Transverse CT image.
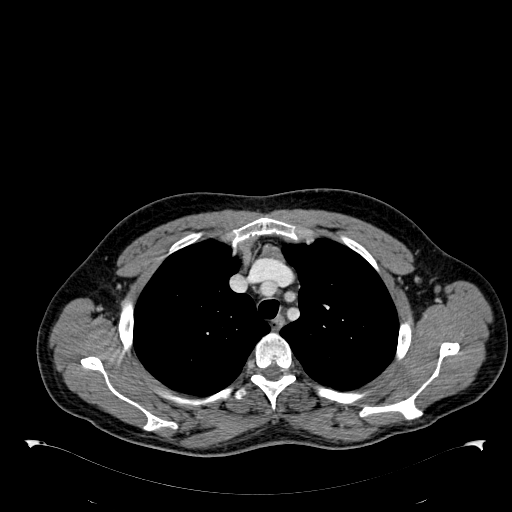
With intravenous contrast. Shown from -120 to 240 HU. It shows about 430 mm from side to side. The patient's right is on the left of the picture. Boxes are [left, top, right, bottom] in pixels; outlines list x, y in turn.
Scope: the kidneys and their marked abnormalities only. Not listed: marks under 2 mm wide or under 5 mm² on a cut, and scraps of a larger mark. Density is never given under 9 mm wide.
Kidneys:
The slice lies above the level of the kidneys, by about 22 cm; no kidney tissue is cut.